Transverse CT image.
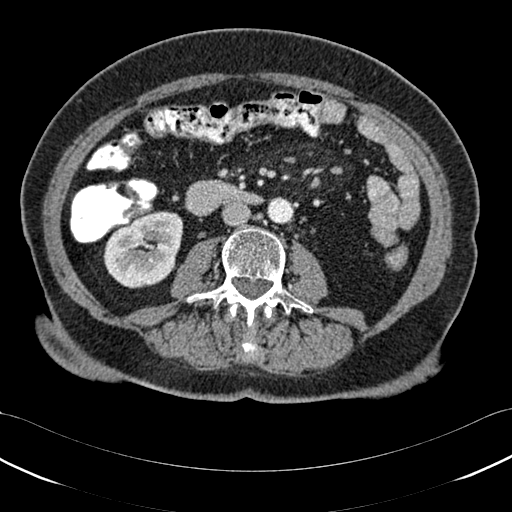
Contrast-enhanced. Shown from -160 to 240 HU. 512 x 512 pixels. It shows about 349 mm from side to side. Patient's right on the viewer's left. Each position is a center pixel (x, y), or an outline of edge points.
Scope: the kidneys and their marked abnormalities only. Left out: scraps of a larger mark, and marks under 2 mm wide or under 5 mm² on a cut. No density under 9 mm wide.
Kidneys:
Right kidney tissue: outline (160, 211) (169, 211) (170, 213) (175, 213) (182, 219) (183, 222) (182, 241) (180, 242) (178, 252) (176, 253) (175, 264) (173, 265) (172, 271) (160, 282) (139, 289) (128, 288) (127, 286) (117, 282) (109, 273) (109, 269) (106, 266) (106, 261) (104, 260) (107, 242) (110, 240) (111, 236) (117, 230) (122, 229) (126, 226) (130, 226) (136, 220) (141, 219) (142, 217) (147, 216) (148, 214) (153, 214) (155, 212), cut through its lower pole. This cut lies at the very end of the left kidney.
No focal lesion is recorded in the right kidney on this cut.